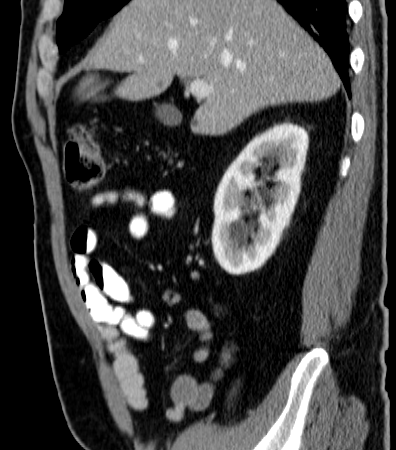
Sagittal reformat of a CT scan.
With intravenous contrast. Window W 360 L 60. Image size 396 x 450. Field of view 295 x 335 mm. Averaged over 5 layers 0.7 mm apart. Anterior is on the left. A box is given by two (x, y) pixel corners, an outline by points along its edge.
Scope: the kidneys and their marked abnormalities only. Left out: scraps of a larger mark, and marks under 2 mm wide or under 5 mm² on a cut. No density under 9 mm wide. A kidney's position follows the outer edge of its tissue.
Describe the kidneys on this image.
The right renal parenchyma is at (210, 121)-(309, 278).
The right kidney shows no marked focal abnormality here.